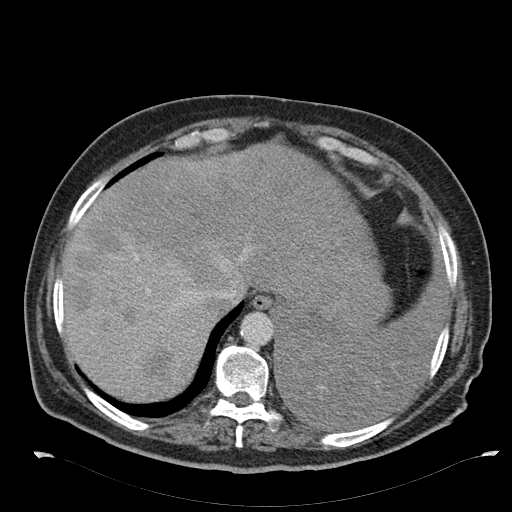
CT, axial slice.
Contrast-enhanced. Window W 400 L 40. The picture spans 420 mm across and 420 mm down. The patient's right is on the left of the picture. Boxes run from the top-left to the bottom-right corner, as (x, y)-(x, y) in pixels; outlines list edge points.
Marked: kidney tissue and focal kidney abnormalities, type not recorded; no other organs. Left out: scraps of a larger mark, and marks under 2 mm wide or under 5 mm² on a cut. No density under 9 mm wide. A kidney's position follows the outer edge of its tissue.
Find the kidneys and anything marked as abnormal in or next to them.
The slice lies above the level of the kidneys, by roughly 6 cm; no kidney tissue is cut.